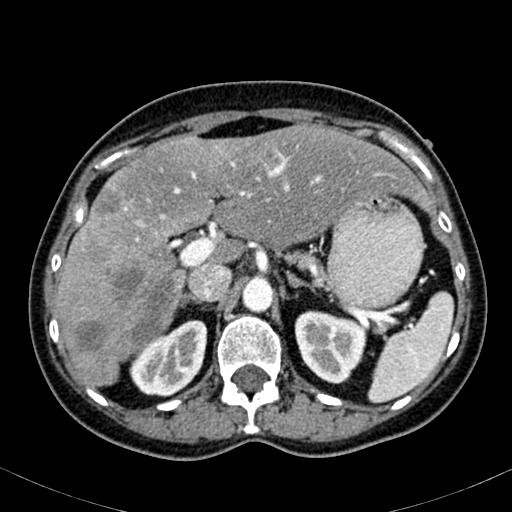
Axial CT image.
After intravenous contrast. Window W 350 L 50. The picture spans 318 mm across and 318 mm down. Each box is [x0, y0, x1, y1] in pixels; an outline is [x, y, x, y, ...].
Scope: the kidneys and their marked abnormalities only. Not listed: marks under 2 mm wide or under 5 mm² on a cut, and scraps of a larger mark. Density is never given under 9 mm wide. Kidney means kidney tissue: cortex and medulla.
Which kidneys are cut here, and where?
Right kidney [127, 319, 209, 398]; the slice crosses its upper third. Left kidney tissue: [293, 309, 368, 385], cut through its upper third.
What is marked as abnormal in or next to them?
No focal abnormality is marked in either kidney on this image.